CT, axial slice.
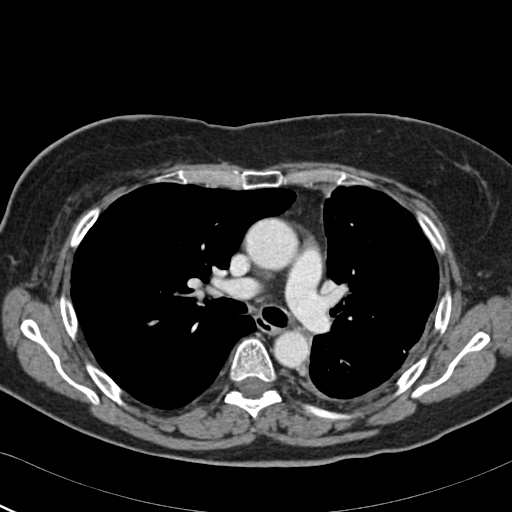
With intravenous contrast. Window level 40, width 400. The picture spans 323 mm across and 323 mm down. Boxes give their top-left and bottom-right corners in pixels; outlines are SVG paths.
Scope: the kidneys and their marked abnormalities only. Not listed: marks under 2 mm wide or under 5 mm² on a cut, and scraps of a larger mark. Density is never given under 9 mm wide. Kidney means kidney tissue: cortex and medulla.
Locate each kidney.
The slice lies above the level of the kidneys, by about 16 cm; no kidney tissue is cut.
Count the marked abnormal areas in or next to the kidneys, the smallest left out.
None.